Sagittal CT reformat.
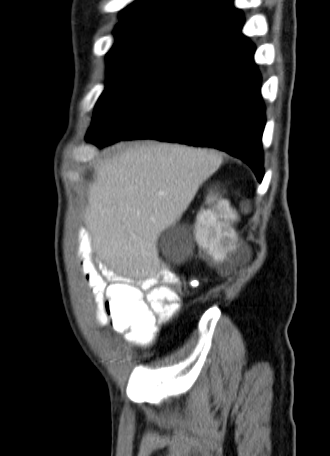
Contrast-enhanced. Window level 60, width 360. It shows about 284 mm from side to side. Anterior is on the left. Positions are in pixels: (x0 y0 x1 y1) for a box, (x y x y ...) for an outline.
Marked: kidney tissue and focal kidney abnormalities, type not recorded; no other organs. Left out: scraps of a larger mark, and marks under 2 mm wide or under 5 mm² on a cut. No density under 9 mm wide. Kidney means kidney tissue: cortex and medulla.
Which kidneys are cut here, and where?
Right kidney tissue: outline (209 190 223 191 230 206 236 211 238 220 236 227 240 239 238 242 240 245 230 252 227 256 227 260 224 262 214 262 210 260 210 257 208 256 208 248 198 249 195 241 194 231 190 226 196 222 200 212 208 206 206 205).
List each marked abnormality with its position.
Focal abnormality of the right kidney, anterior part, 36 by 31 mm, at (159 222 196 266); attenuation near 15 HU, near water density, lower than the kidney tissue beside it (about 105 HU).
Focal abnormality of the right kidney, posterior part, 46 by 30 mm, outline (239 245 248 245 251 248 252 259 246 264 246 268 244 270 238 270 229 277 220 277 215 269 210 267 198 254 198 251 201 247 204 248 208 247 209 248 208 254 210 256 211 260 215 262 223 262 227 259 227 255 229 252); average density 10 HU, hypodense to the adjacent parenchyma (110 HU).
Right renal focal abnormality, at (206 182 221 191); only its edge is cut here.
6 by 4 mm focal abnormality of the right kidney, at (215 215 225 222).
Right renal focal abnormality, at (238 198 252 216); only its edge is cut here.